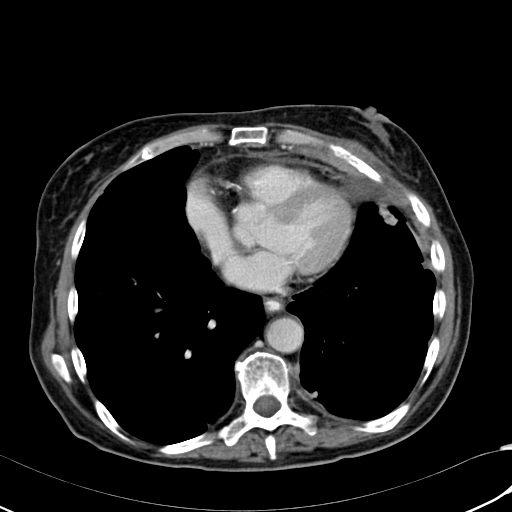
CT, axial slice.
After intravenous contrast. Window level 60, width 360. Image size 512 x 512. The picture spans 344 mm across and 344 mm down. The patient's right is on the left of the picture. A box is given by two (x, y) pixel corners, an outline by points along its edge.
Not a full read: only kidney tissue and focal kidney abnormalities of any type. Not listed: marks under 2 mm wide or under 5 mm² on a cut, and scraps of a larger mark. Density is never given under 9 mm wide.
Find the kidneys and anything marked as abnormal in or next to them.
This slice is roughly 8 cm above the level of the kidneys and shows no kidney.